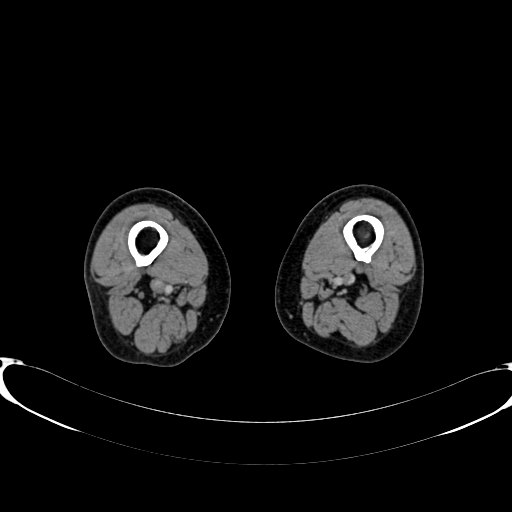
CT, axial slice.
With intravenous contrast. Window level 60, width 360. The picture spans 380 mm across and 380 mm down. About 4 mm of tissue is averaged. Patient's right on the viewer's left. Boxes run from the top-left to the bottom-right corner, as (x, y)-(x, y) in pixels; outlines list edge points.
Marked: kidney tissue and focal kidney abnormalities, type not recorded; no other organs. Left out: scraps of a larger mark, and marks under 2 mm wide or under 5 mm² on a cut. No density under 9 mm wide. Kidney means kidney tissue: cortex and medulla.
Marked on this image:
The slice lies below the level of the kidneys, by about 43 cm; no kidney tissue is cut.